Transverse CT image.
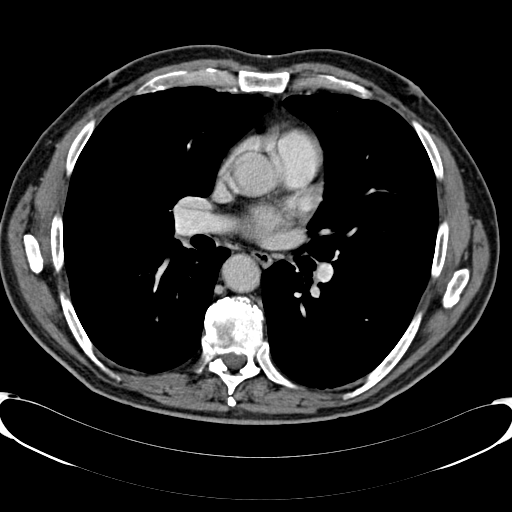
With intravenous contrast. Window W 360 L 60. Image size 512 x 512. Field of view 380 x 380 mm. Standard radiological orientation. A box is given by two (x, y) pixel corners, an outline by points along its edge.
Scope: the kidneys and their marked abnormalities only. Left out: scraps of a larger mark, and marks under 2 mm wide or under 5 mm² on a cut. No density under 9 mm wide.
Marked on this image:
This slice is roughly 14 cm above the level of the kidneys and shows no kidney.